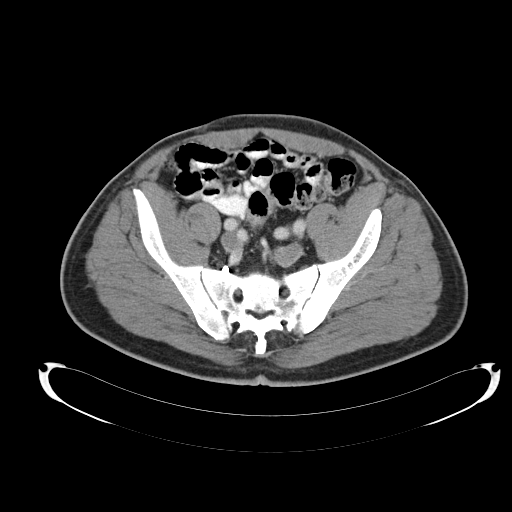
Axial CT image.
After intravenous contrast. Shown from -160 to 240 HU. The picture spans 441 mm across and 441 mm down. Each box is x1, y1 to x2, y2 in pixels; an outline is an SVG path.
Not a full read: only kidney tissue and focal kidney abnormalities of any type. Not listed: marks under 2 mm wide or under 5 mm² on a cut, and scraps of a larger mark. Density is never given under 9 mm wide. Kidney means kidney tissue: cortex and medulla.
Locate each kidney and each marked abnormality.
The slice lies below the level of the kidneys, by about 10 cm; no kidney tissue is cut.